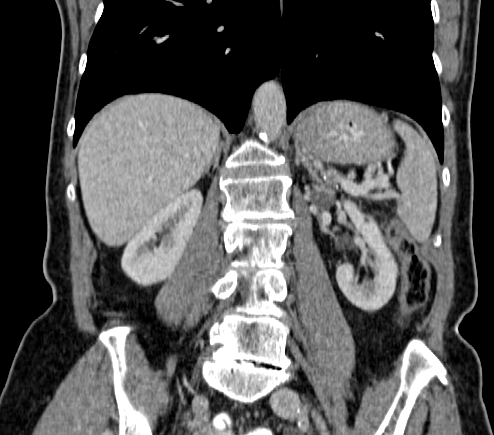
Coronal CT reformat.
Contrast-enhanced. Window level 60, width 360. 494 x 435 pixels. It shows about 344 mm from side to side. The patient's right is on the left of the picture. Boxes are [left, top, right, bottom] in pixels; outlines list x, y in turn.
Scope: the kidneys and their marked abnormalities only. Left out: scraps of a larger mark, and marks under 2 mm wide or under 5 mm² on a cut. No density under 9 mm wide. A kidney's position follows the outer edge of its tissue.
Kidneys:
Right kidney tissue: [119, 187, 204, 286]. The left renal parenchyma is at [334, 198, 399, 316].
Abnormality of the left kidney, at [363, 216, 372, 223]; smaller than 5 mm in this plane.
The right kidney shows no marked abnormality here.